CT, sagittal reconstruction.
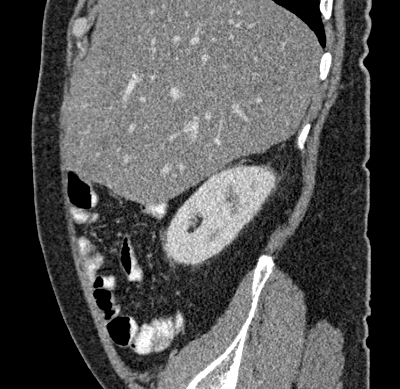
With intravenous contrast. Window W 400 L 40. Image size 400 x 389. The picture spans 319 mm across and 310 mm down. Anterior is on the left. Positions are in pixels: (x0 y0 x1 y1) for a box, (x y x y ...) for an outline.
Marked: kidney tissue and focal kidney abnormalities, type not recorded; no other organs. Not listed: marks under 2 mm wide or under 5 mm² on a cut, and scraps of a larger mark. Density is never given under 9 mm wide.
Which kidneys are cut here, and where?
The right renal parenchyma is at (163 164 277 268).
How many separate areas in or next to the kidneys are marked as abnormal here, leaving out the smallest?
None.
No abnormality is recorded in the right kidney on this cut.